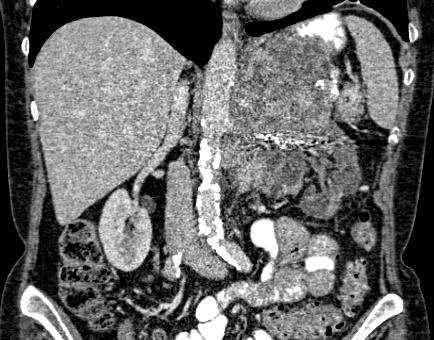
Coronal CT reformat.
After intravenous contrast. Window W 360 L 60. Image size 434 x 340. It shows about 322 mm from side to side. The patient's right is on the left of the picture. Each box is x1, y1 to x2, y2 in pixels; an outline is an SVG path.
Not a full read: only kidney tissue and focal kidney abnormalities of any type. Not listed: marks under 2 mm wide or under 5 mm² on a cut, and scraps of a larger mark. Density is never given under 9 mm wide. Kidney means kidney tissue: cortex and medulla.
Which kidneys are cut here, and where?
Right kidney tissue: outline M117 190H125L133 200L136 199L138 204L148 211L152 225V240L148 255L145 258L143 264L132 272L121 271L109 261L106 256L105 249L103 247L99 230L103 208L107 200Z. No left kidney on this image.
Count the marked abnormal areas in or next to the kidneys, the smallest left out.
None.
The right kidney shows no marked focal abnormality here.